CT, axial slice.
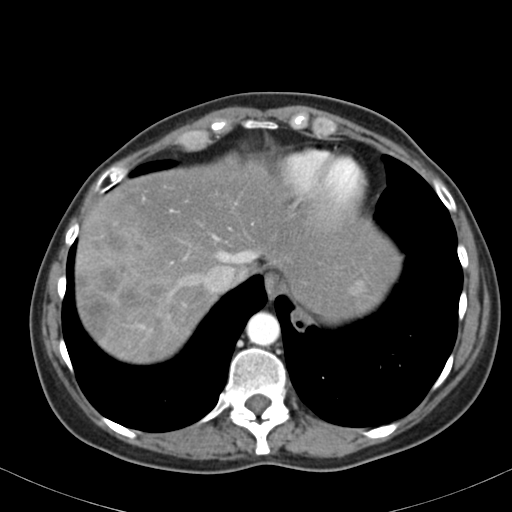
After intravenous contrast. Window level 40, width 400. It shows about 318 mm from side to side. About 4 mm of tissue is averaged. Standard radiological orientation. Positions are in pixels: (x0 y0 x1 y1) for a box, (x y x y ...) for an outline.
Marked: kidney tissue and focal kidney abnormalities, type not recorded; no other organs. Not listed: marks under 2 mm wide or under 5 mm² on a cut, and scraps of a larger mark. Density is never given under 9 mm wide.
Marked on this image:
This slice is roughly 4 cm above the level of the kidneys and shows no kidney.